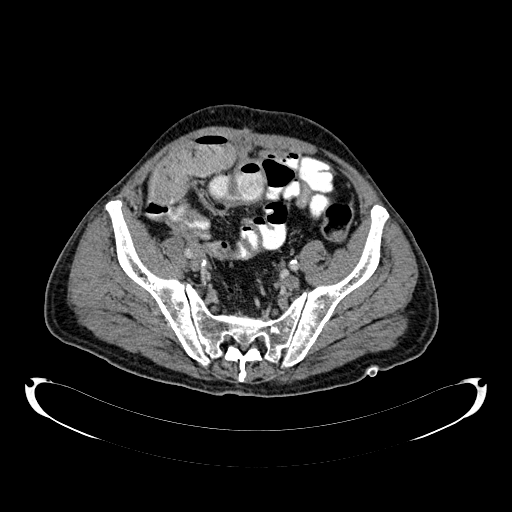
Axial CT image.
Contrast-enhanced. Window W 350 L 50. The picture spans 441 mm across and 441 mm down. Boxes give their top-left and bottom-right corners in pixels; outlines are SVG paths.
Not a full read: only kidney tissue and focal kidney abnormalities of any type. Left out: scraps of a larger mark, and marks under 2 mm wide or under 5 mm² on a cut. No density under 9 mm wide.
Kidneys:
This slice is about 5 cm below the level of the kidneys and shows no kidney.